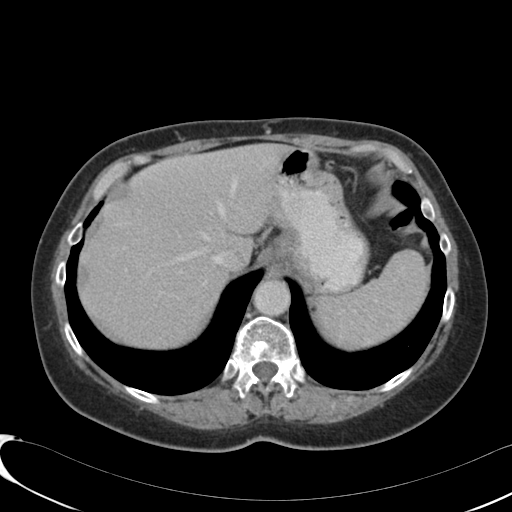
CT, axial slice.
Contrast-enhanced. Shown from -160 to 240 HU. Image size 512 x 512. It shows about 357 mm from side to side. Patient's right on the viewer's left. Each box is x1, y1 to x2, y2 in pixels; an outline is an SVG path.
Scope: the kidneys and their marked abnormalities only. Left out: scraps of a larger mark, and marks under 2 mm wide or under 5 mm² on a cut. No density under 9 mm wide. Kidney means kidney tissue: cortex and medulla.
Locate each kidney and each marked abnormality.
This slice is less than 3 cm above the level of the kidneys and shows no kidney.